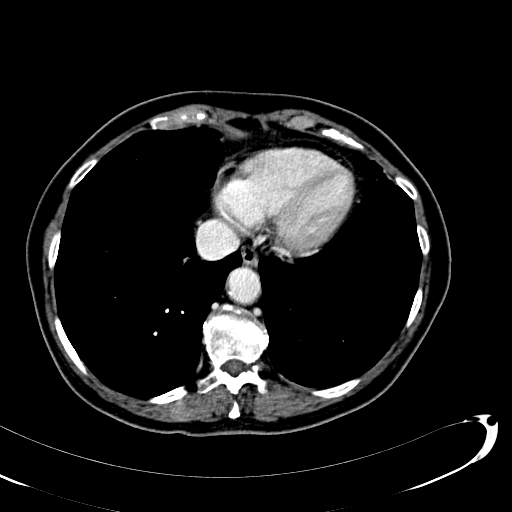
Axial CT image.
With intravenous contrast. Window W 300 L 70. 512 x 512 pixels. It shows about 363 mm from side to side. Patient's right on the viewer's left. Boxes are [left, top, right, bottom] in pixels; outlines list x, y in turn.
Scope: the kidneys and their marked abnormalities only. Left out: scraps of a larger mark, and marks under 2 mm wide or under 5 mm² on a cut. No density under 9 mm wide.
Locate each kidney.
The slice lies above the level of the kidneys, by about 6 cm; no kidney tissue is cut.
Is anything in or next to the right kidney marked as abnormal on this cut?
No.
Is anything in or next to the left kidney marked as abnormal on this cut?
No.